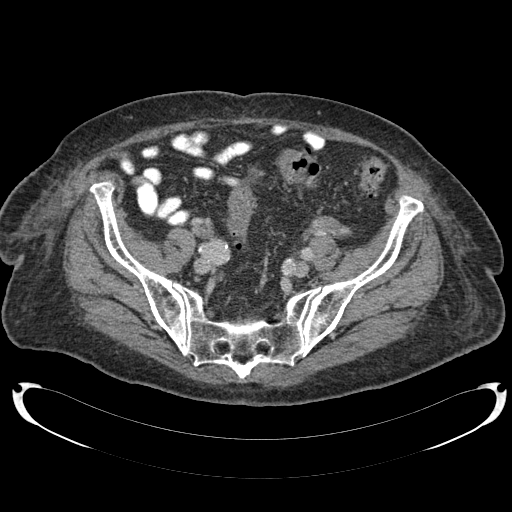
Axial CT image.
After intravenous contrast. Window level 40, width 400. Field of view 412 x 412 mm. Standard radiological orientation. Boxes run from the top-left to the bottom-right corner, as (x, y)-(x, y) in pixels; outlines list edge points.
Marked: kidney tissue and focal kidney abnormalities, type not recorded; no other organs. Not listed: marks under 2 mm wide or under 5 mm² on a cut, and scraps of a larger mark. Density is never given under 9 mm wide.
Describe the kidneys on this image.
The slice lies below the level of the kidneys, by roughly 8 cm; no kidney tissue is cut.